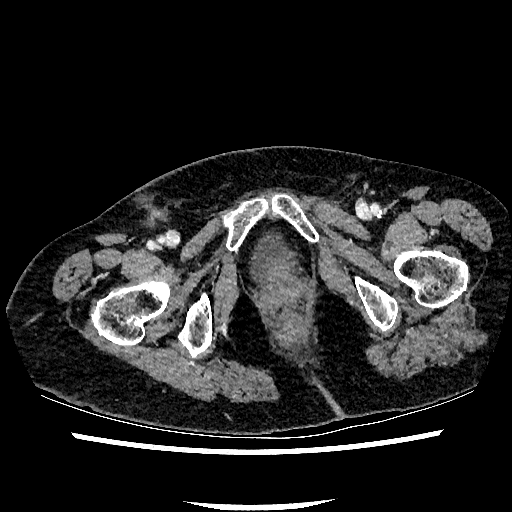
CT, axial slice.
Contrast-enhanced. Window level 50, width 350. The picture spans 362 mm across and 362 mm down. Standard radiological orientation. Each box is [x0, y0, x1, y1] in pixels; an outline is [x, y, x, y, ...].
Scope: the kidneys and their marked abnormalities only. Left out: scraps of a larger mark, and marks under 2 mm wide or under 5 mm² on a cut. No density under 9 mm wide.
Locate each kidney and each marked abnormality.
This slice is about 18 cm below the level of the kidneys and shows no kidney.